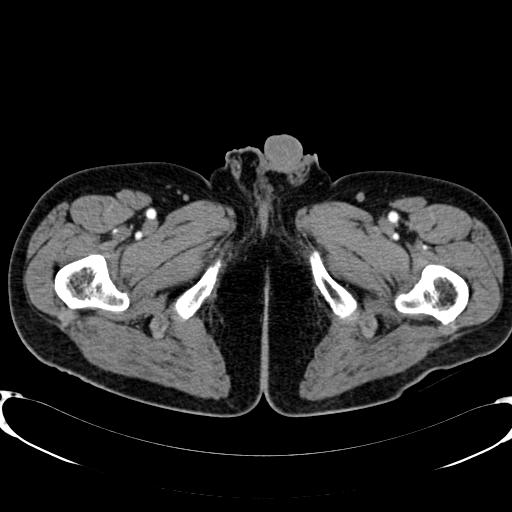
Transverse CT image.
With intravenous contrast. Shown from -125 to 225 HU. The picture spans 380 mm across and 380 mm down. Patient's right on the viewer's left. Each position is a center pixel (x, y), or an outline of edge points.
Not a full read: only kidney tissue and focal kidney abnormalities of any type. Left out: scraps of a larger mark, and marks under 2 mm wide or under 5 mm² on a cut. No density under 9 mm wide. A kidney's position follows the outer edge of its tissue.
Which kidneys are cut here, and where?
No kidney is on this slice, which lies about 26 cm below the level of the kidneys.
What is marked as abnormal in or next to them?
None.